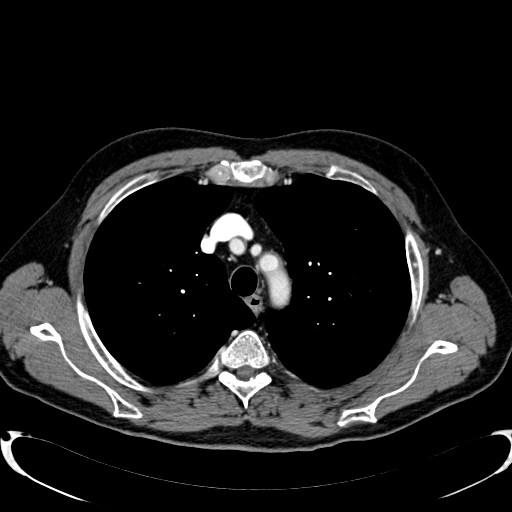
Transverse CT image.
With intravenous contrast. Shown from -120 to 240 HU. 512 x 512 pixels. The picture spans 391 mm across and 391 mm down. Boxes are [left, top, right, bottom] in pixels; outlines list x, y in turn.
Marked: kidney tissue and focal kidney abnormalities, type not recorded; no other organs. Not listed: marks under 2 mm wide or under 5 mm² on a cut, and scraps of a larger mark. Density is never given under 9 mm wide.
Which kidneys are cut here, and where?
This slice is roughly 24 cm above the level of the kidney and shows no kidney.
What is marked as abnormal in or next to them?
None.